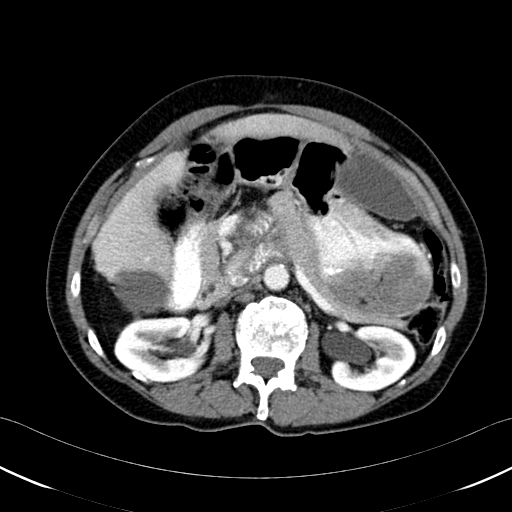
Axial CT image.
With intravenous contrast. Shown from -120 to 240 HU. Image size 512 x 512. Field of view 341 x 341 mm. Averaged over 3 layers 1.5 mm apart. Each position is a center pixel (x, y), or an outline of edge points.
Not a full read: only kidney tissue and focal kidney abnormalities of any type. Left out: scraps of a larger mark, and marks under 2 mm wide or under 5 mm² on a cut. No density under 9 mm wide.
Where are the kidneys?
Right kidney tissue: outline (169, 318) (188, 319) (189, 328) (187, 331) (187, 336) (185, 335) (182, 337) (174, 337) (171, 340) (165, 341) (159, 344) (155, 348) (154, 351) (159, 357) (165, 360) (173, 358) (191, 359) (200, 357) (201, 361) (192, 373) (185, 376) (181, 380) (171, 382) (150, 381) (145, 376) (130, 368) (123, 366) (119, 362) (115, 354) (115, 342) (116, 343) (119, 340) (123, 332) (127, 328) (132, 324) (136, 323) (136, 321) (138, 320), cut through its mid portion. Left kidney tissue: outline (361, 327) (383, 327) (395, 330) (396, 332) (404, 335) (411, 342) (416, 354) (413, 365) (408, 369) (408, 371) (404, 375) (402, 375) (396, 381) (388, 384) (383, 389) (379, 389) (372, 392) (366, 392) (364, 390) (352, 390) (350, 387) (344, 386) (343, 384) (339, 383) (333, 377) (333, 365) (336, 362) (344, 361) (344, 363) (347, 363) (355, 371) (364, 373) (372, 369) (377, 364) (378, 359) (384, 355) (383, 352) (374, 345) (374, 342) (363, 341) (357, 336) (356, 331), cut through its mid portion.
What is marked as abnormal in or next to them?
No lesion is recorded in either kidney on this cut.